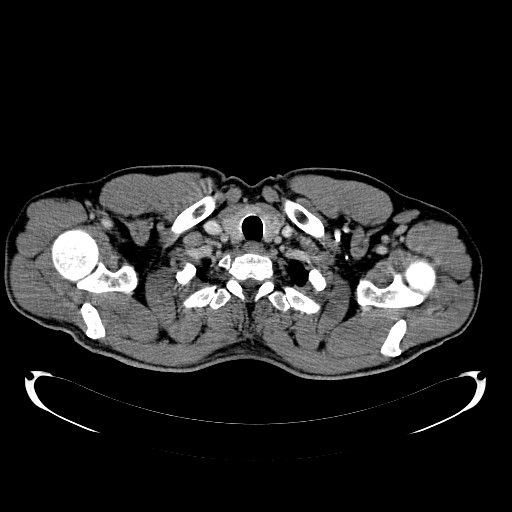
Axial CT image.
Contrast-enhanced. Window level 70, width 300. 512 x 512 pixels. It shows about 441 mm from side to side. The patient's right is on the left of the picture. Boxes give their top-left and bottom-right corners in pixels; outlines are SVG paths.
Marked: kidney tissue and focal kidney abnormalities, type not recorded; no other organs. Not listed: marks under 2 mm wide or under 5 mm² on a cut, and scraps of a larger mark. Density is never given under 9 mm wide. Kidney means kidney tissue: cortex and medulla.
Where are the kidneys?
The slice lies above the level of the kidneys, by about 29 cm; no kidney tissue is cut.
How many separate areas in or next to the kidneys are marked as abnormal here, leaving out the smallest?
None.